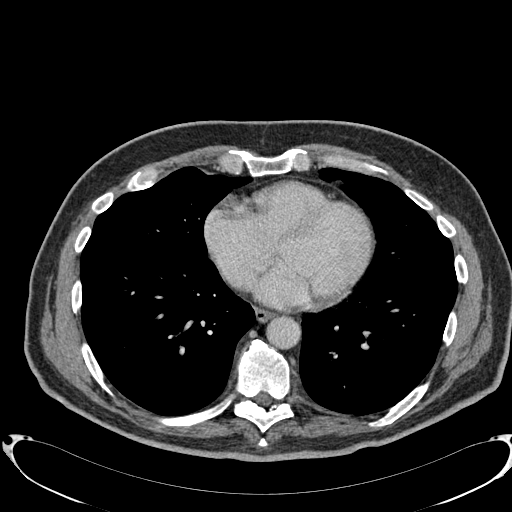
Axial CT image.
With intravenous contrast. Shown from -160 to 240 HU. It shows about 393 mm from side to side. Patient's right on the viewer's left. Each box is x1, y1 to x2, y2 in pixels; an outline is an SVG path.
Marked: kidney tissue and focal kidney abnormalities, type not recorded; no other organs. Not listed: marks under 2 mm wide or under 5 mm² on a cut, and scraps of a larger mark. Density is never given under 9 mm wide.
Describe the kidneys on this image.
No kidney is on this slice, which lies about 11 cm above the level of the kidneys.